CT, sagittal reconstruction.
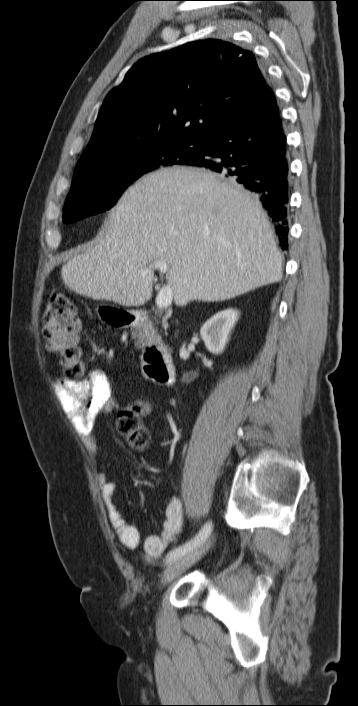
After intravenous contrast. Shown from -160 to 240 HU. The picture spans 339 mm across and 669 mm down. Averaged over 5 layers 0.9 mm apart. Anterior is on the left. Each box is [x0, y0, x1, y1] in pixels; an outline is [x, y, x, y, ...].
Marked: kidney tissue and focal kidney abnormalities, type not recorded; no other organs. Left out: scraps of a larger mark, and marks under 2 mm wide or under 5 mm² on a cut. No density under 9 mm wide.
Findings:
Right kidney [199, 306, 240, 356].